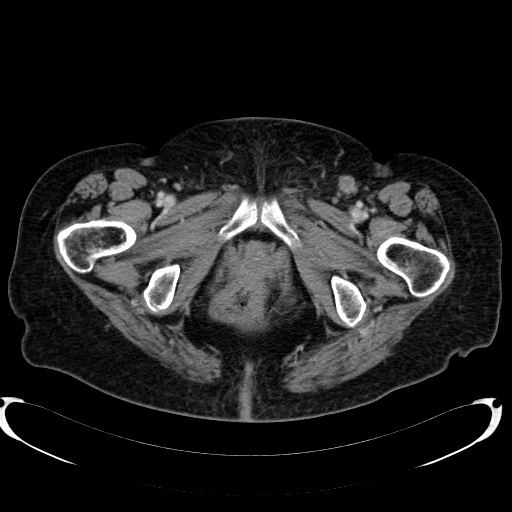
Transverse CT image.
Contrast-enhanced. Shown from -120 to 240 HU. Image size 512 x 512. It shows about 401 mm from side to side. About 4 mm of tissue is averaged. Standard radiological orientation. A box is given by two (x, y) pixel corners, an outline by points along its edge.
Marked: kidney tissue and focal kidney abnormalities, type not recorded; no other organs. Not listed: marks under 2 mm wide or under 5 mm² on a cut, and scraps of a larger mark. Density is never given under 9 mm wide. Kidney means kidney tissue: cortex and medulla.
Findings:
This slice is about 17 cm below the level of the kidneys and shows no kidney.